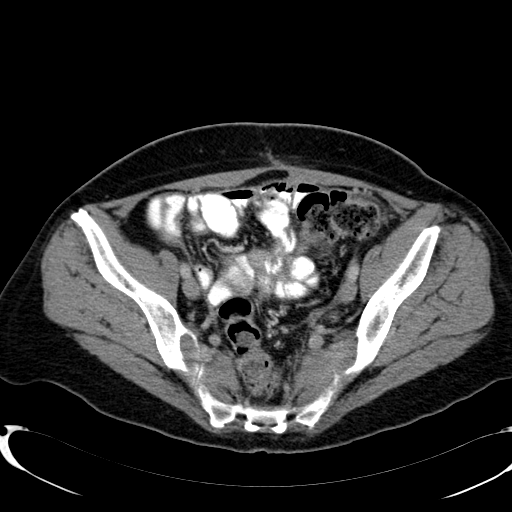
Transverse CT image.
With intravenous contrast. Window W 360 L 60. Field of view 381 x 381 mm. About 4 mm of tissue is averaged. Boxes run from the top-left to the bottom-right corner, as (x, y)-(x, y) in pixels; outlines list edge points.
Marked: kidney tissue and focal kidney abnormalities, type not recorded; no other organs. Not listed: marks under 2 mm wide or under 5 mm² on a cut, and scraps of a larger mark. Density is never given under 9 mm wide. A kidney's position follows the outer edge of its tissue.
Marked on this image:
No kidney is on this slice, which lies roughly 9 cm below the level of the kidneys.